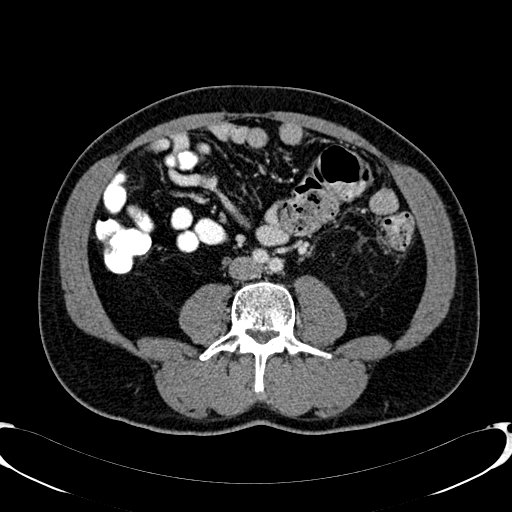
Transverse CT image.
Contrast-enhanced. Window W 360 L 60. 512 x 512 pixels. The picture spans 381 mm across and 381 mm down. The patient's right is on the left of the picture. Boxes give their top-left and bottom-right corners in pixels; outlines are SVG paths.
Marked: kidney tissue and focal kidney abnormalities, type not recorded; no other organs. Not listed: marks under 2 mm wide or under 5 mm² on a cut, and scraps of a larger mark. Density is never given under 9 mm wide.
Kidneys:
This slice is less than 3 cm below the level of the kidneys and shows no kidney.